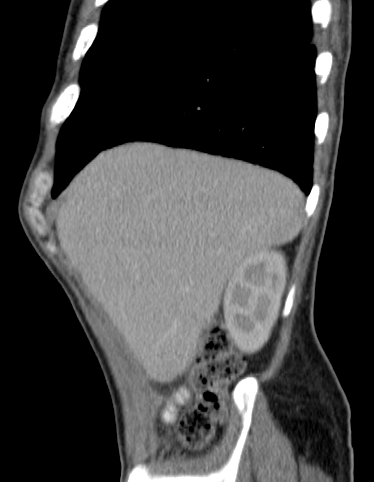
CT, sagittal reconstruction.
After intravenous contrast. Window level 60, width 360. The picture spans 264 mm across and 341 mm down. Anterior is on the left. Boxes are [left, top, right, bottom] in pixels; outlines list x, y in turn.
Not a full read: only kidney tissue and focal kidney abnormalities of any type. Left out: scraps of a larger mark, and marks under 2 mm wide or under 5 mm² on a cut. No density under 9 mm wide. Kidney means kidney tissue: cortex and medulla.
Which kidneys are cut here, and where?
Right kidney tissue: [222, 248, 290, 355].
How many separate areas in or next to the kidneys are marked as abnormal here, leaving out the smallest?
None to list on this cut.